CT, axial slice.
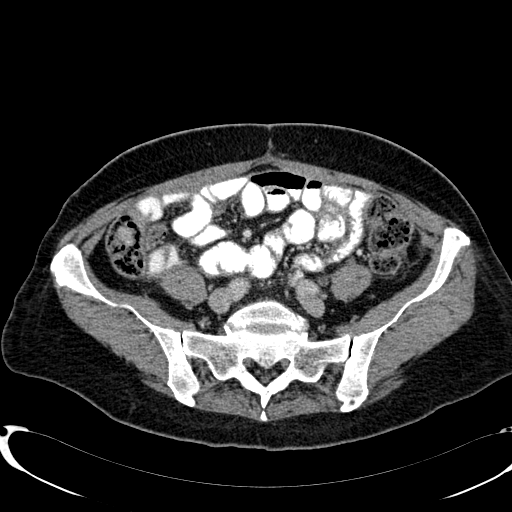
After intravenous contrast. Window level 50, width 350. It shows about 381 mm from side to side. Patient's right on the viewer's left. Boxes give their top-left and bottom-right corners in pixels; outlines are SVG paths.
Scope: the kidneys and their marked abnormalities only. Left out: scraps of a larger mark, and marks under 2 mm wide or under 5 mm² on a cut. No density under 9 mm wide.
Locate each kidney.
This slice is about 5 cm below the level of the kidneys and shows no kidney.
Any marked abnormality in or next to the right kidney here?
No.
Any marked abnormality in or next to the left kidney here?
No.